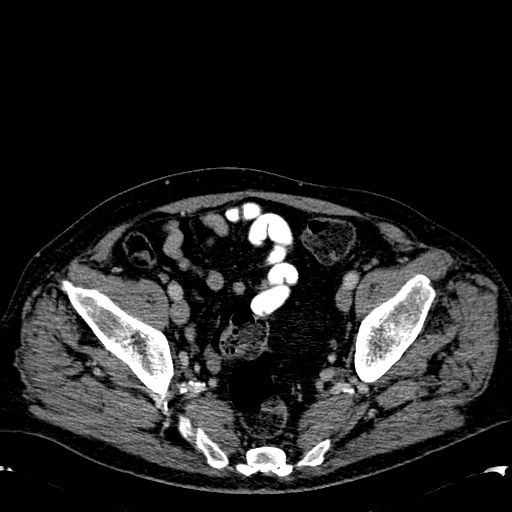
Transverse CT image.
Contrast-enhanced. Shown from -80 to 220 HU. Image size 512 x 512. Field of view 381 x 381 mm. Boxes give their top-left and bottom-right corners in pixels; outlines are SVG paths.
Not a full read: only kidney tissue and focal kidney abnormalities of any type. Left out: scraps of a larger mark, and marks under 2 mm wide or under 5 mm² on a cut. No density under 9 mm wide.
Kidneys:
The slice lies below the level of the kidneys, by about 13 cm; no kidney tissue is cut.